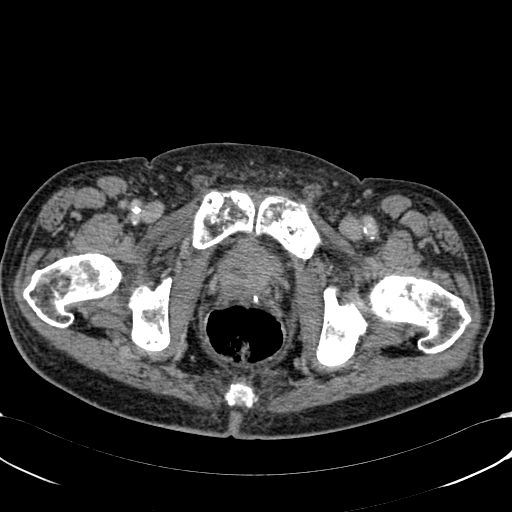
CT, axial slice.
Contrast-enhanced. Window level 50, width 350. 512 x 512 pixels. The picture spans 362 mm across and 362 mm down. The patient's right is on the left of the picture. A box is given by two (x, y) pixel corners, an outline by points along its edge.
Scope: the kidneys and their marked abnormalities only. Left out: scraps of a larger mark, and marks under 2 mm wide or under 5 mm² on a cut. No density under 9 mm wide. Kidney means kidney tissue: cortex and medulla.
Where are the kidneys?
The slice lies below the level of the kidneys, by roughly 18 cm; no kidney tissue is cut.
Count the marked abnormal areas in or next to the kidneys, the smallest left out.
None.